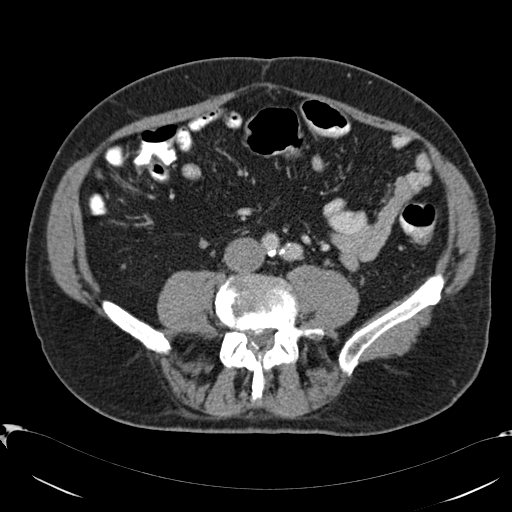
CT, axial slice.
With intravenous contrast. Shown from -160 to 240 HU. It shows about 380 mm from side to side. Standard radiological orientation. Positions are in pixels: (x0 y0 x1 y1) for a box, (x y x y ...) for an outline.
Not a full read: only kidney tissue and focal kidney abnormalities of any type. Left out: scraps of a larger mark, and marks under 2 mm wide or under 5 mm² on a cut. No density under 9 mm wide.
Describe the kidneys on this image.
The slice lies below the level of the kidney, by roughly 4 cm; no kidney tissue is cut.